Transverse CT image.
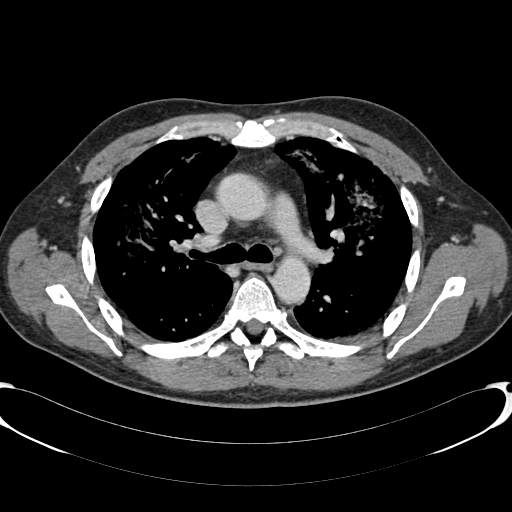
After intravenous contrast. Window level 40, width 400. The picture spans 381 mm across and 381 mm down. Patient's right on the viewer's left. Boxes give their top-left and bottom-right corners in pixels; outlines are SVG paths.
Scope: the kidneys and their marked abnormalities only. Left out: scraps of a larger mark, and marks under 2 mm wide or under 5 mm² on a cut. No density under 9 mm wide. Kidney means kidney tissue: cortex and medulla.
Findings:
The slice lies above the level of the kidneys, by roughly 15 cm; no kidney tissue is cut.